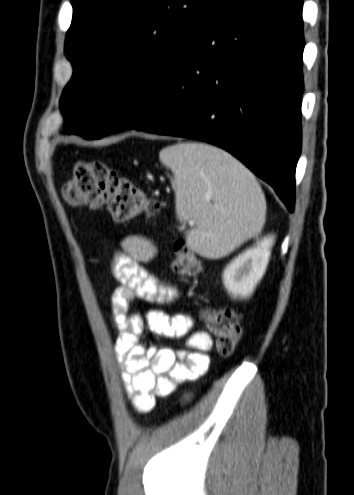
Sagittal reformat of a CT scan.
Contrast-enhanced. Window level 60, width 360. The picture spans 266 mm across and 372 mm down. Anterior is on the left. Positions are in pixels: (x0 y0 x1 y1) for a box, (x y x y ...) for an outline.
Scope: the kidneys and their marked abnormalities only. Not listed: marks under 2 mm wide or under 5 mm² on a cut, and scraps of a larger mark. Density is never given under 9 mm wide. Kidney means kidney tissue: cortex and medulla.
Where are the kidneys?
The left renal parenchyma is at (221 235 276 301).
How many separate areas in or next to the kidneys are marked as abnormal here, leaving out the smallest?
None.
No focal abnormality is marked in the left kidney on this image.